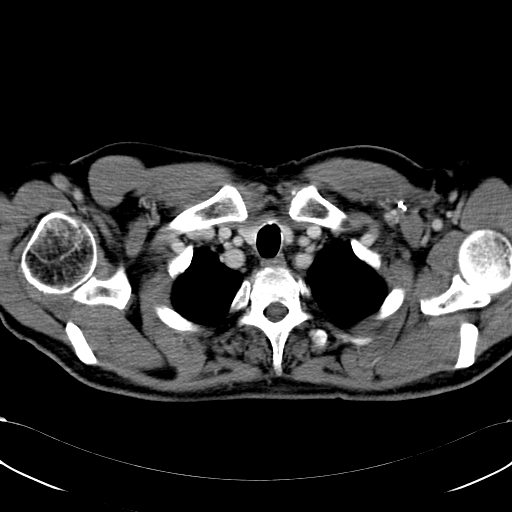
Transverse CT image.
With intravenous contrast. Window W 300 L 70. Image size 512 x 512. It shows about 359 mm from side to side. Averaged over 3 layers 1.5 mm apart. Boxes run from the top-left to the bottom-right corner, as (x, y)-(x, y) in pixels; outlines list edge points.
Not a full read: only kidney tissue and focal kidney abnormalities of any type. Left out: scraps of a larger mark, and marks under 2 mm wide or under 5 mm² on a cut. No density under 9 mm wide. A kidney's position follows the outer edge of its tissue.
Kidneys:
The slice lies above the level of the kidneys, by roughly 27 cm; no kidney tissue is cut.